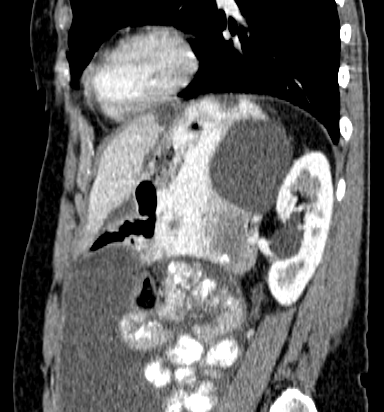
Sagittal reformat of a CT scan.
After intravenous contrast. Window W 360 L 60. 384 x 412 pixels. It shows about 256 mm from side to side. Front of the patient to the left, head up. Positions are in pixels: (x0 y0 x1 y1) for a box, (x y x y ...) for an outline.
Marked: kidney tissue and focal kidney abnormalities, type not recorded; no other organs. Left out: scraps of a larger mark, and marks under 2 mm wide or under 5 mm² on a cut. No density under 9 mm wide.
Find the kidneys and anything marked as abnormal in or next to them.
Left kidney tissue: outline (307 151 322 151 330 165 331 181 333 187 331 220 329 222 329 230 326 232 322 247 322 259 316 265 313 275 307 283 306 288 300 297 293 304 279 304 271 295 271 292 268 288 268 273 270 271 271 264 274 261 284 261 286 259 290 259 302 246 306 228 305 201 308 199 308 197 300 194 298 197 294 198 292 207 283 212 280 212 278 209 276 198 279 194 281 185 284 182 286 176 297 160).
No focal lesion is recorded in the left kidney on this cut.